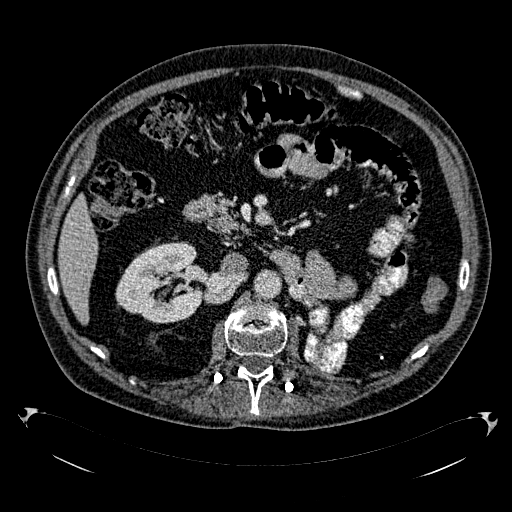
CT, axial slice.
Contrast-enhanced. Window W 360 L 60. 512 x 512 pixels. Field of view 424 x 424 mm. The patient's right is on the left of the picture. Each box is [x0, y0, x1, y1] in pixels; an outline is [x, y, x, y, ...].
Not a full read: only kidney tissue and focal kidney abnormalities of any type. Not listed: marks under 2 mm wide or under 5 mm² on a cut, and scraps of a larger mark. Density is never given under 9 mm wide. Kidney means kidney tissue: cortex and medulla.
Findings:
Right kidney tissue: outline [160, 245, 188, 246, 194, 250, 194, 257, 192, 262, 180, 274, 171, 276, 162, 274, 161, 283, 158, 289, 152, 293, 152, 295, 159, 301, 166, 301, 178, 296, 191, 288, 197, 288, 202, 293, 202, 303, 200, 307, 197, 308, 192, 314, 184, 319, 168, 323, 154, 323, 154, 321, 150, 321, 140, 316, 132, 314, 121, 305, 119, 306, 116, 299, 116, 294, 121, 280, 125, 272, 134, 260, 145, 252]; the slice crosses its mid portion. The left kidney is absent.
The right kidney shows no marked focal lesion here.